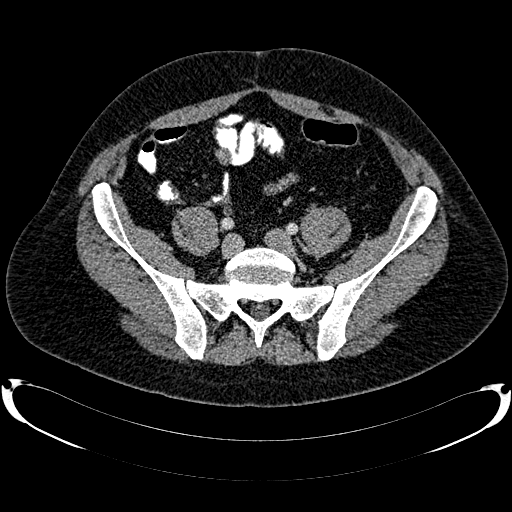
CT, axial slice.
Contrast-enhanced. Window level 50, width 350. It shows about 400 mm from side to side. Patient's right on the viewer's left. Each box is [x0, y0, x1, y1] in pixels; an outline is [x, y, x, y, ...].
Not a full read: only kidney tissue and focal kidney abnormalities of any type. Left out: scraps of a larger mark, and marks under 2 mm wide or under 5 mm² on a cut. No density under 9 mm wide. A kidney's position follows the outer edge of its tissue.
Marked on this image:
The slice lies below the level of the kidneys, by about 9 cm; no kidney tissue is cut.